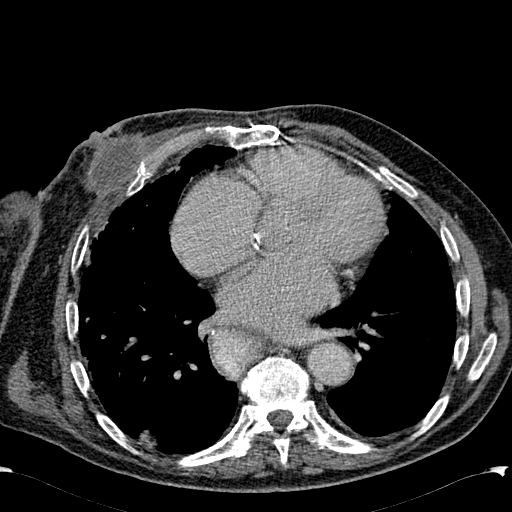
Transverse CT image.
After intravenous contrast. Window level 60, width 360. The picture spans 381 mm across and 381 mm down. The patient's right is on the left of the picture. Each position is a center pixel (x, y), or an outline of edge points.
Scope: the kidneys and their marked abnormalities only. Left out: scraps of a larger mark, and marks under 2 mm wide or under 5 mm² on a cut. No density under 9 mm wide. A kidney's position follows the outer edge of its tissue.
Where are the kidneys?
The slice lies above the level of the kidneys, by roughly 10 cm; no kidney tissue is cut.
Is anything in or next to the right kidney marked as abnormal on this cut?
No.
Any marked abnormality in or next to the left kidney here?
No.